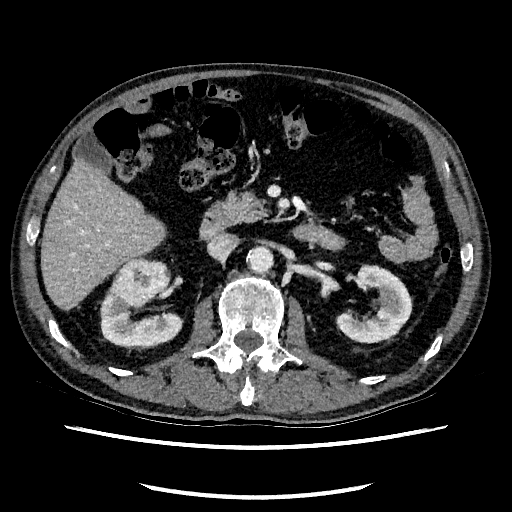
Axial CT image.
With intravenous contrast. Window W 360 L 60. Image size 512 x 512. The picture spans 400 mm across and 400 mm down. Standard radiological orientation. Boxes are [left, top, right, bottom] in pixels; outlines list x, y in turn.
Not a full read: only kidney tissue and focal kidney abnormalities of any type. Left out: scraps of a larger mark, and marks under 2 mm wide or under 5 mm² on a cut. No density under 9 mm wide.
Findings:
Right kidney tissue: [99, 258, 184, 350], at the level of its interpolar region. Left kidney [334, 264, 413, 345], at the level of its interpolar region.
Focal abnormality of the right kidney, at [134, 269, 149, 287]; only its edge is cut here. 6 x 5 mm focal abnormality of the right kidney, anteromedial part, at [164, 269, 172, 278].
No focal abnormality is marked in the left kidney on this image.
Impression: two marked focal abnormalities on this image.